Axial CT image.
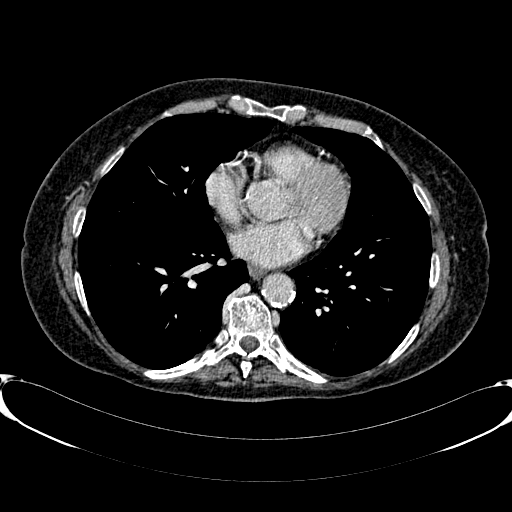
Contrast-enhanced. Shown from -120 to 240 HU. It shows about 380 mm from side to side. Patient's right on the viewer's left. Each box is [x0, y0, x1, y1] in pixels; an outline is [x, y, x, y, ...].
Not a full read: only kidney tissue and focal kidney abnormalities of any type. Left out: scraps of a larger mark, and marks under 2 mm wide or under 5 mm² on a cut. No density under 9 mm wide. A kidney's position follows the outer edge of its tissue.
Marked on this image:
No kidney is on this slice, which lies about 13 cm above the level of the kidney.